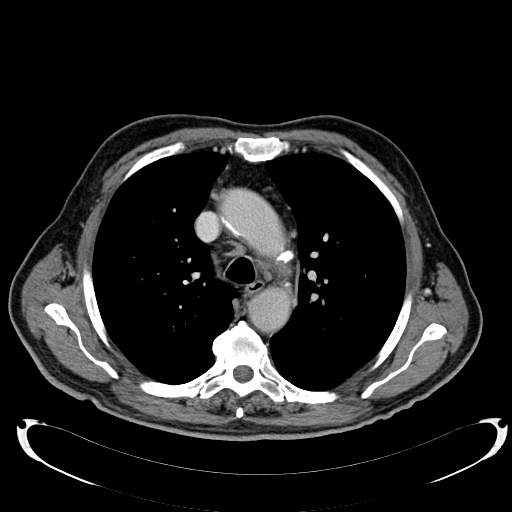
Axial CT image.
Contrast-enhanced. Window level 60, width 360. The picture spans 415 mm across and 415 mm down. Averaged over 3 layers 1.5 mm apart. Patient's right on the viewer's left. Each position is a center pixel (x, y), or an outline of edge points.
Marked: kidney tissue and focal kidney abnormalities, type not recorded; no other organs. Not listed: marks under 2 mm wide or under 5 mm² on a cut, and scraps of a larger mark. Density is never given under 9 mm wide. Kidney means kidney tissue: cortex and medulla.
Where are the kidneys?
The slice lies above the level of the kidneys, by roughly 22 cm; no kidney tissue is cut.
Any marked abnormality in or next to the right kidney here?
No.
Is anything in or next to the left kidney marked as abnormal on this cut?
No.